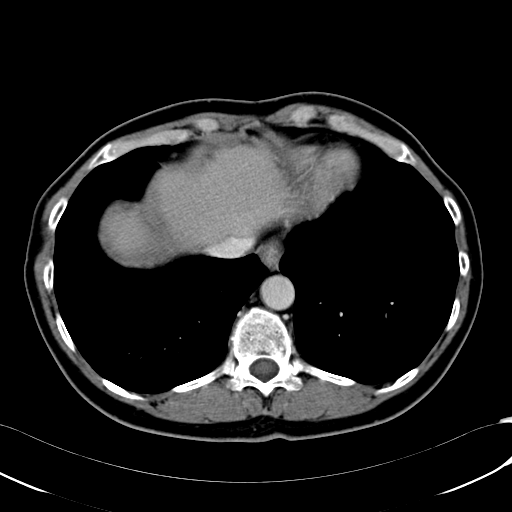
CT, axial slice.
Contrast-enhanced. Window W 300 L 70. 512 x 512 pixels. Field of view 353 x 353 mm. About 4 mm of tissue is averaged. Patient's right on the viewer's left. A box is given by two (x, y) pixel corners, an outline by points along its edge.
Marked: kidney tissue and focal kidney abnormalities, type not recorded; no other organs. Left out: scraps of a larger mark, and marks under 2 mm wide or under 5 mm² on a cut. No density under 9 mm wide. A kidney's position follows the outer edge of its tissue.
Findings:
No kidney is on this slice, which lies about 4 cm above the level of the kidneys.